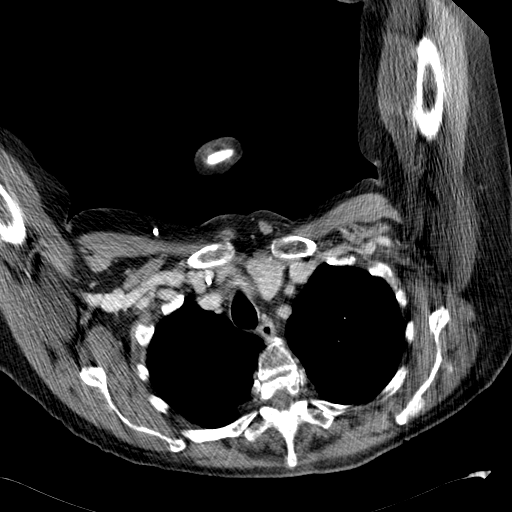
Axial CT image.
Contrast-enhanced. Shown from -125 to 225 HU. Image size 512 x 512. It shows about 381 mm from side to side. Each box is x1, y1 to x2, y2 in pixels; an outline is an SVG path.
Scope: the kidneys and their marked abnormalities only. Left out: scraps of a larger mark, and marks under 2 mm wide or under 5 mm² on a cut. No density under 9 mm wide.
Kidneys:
No kidney is on this slice, which lies about 18 cm above the level of the kidneys.